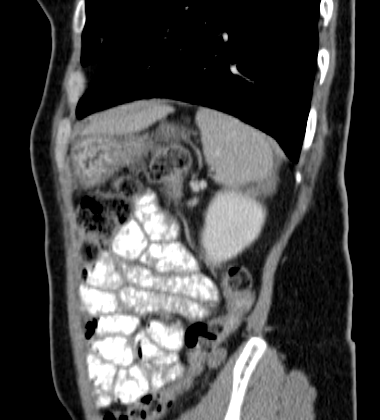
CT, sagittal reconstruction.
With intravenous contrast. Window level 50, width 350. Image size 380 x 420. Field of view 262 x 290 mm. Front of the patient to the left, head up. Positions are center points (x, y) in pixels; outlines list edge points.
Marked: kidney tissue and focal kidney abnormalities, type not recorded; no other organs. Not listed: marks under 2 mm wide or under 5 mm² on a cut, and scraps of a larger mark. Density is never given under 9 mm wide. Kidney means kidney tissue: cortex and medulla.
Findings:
Left kidney tissue: outline (223, 188) (230, 188) (236, 191) (247, 192) (247, 194) (264, 209) (265, 215) (261, 230) (258, 233) (258, 238) (236, 256) (214, 265) (205, 257) (205, 252) (202, 249) (202, 233) (206, 225) (207, 211) (210, 206) (210, 203) (217, 193) (227, 190).
No focal abnormality is recorded in the left kidney on this cut.